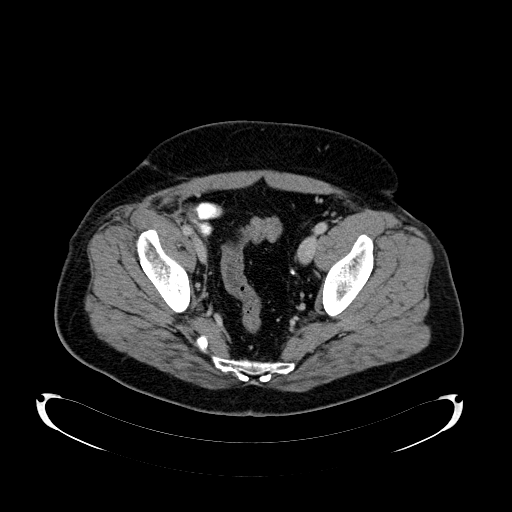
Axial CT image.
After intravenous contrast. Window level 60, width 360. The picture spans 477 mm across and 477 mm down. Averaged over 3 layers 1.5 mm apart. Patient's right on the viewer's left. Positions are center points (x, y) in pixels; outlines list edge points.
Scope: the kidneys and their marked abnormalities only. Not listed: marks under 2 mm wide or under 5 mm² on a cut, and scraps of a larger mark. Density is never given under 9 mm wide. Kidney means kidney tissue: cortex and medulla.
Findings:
The slice lies below the level of the kidneys, by about 15 cm; no kidney tissue is cut.